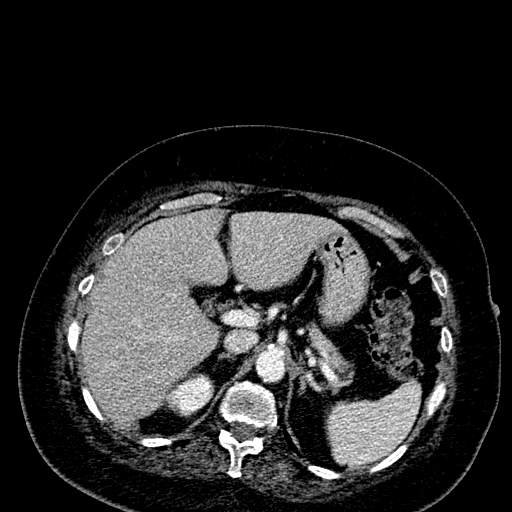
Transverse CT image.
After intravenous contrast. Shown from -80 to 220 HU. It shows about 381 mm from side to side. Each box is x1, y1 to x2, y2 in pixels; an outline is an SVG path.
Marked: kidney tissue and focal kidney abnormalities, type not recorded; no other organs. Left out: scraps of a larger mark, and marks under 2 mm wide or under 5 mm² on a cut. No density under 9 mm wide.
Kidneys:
Right kidney tissue: x1=168 y1=375 x2=216 y2=416, cut through its upper pole. This cut lies at the very end of the left kidney.
No abnormality is recorded in the right kidney on this cut.